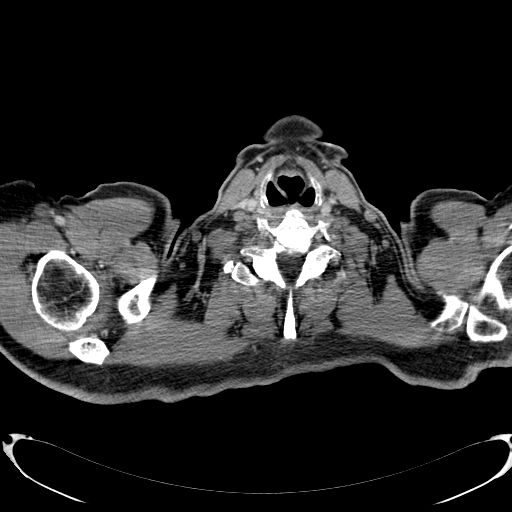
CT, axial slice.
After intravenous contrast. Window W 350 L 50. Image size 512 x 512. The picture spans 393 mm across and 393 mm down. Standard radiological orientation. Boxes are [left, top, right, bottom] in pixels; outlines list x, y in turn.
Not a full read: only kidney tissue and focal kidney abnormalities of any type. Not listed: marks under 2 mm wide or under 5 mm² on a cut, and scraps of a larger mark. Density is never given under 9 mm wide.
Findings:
No kidney is on this slice, which lies about 31 cm above the level of the kidneys.